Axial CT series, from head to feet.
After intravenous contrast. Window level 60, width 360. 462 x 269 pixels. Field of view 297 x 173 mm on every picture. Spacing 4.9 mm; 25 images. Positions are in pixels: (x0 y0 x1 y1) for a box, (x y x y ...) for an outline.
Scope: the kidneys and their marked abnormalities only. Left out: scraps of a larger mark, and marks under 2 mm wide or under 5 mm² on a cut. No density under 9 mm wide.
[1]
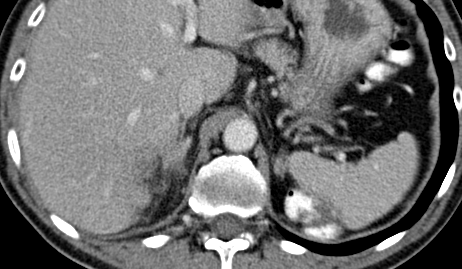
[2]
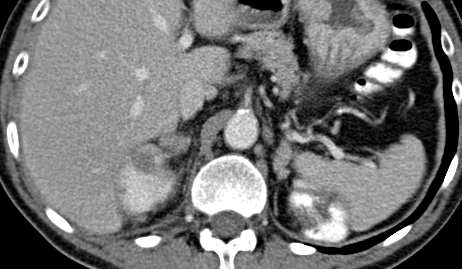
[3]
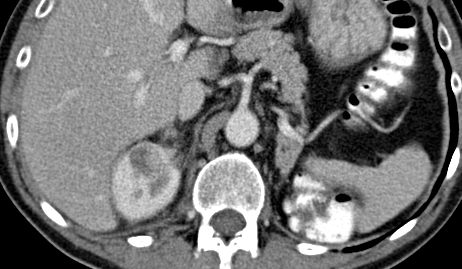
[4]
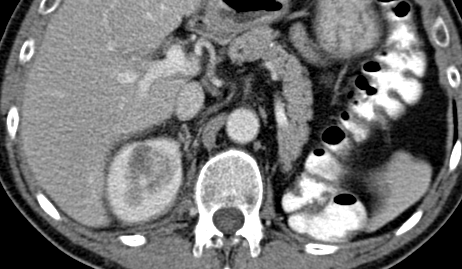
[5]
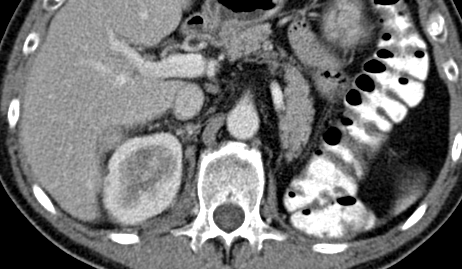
Right kidney: first seen on image 1. Image 1: right kidney (136 185 152 208). Focal abnormality of the right kidney, anterior upper pole, 15 x 14 mm, on images 2 to 5, widest on image 2 at (131 150 156 174); attenuation near 50 HU, lower than the kidney tissue beside it (about 115 HU).
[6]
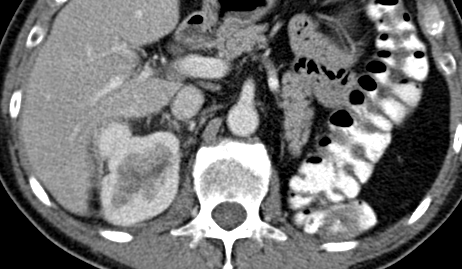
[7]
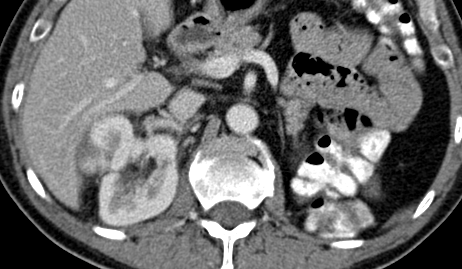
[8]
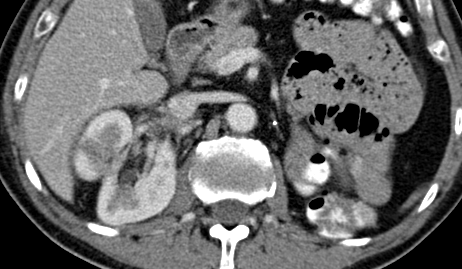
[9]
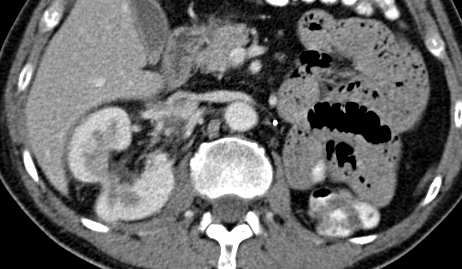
On image 6, right kidney (95 121 181 228).
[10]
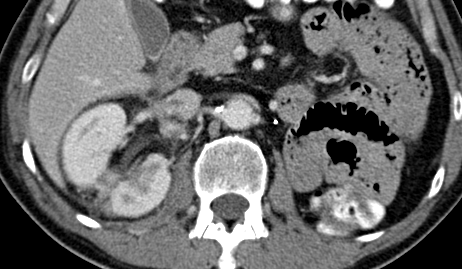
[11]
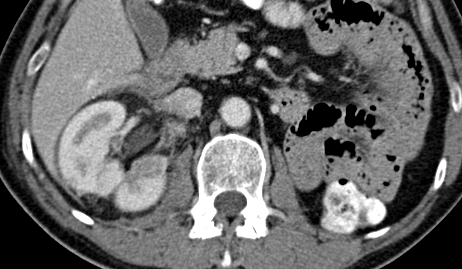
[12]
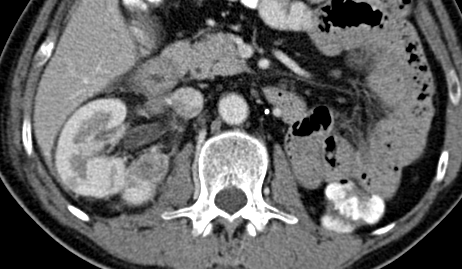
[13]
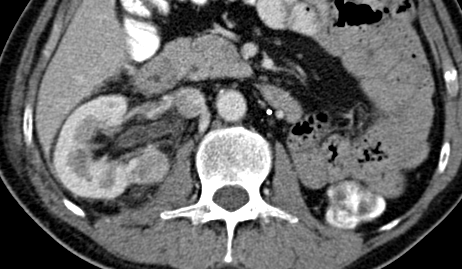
On image 13, right kidney (52 94 144 201). 8 x 8 mm focal abnormality of the right kidney, posterolateral interpolar region, seen from image 11 to 12; on image 12 it is at (63 178 77 192). A further focal abnormality on the right goes on past image 13.
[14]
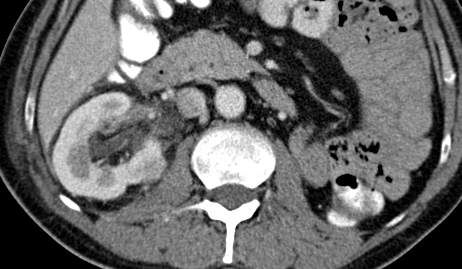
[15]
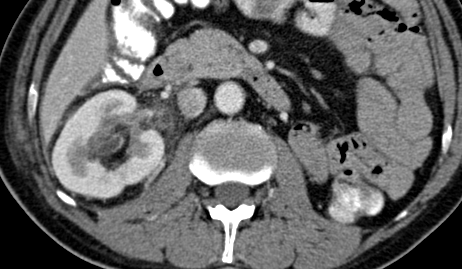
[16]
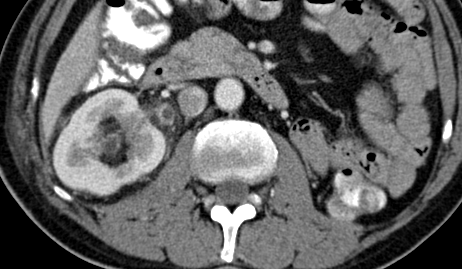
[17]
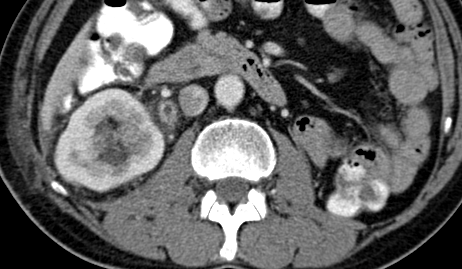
Image 16: right kidney outline (109 88 123 89 129 94 131 94 129 96 133 98 135 94 137 104 139 106 139 121 127 118 124 120 124 122 119 124 118 123 120 120 118 118 109 117 103 119 98 123 96 126 96 152 98 159 102 165 106 168 123 167 128 163 130 155 141 157 146 156 150 150 154 148 154 144 151 136 148 133 139 133 141 127 144 124 146 125 148 123 149 126 151 123 153 129 156 129 163 134 163 138 166 142 166 150 161 162 154 165 145 174 139 175 129 185 125 185 119 191 116 191 111 194 95 195 89 192 88 190 79 190 82 189 76 187 68 187 64 185 57 176 55 166 52 163 52 156 57 140 63 131 70 125 70 120 73 115 98 92 107 90). 24 x 19 mm focal abnormality of the right kidney, medial interpolar region, on images 10 to 14, widest on image 13 at (135 150 169 185); about 90 HU inside. Another focal abnormality on the right continues beyond image 17.
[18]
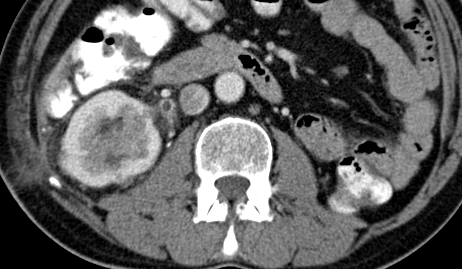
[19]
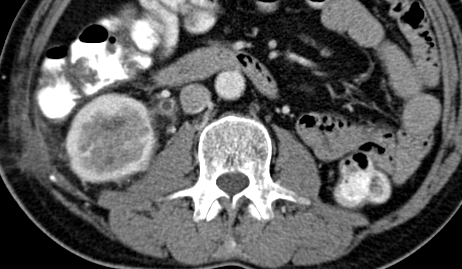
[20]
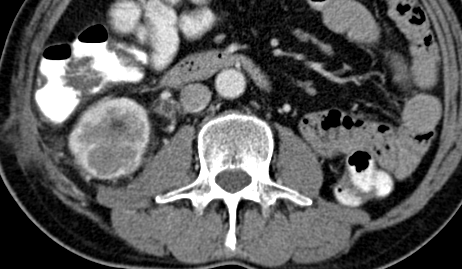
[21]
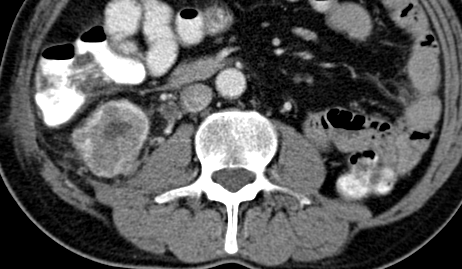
Image 20: right kidney (69 96 152 181). A focal abnormality on the right continues beyond image 21. Right kidney: last seen on image 21.
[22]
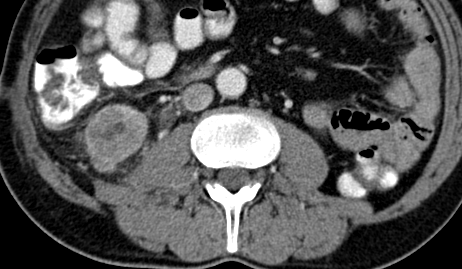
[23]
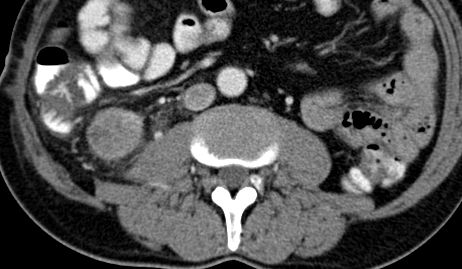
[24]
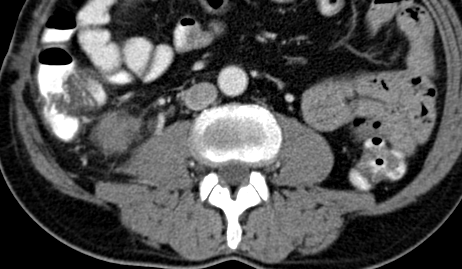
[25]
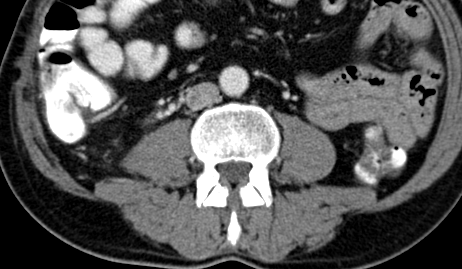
Focal abnormality of the right kidney, from the lower pole to the interpolar region, 47 x 46 mm, on images 14 to 24, widest on image 21 at outline (106 105 117 105 137 113 136 114 138 116 142 116 144 118 146 127 144 133 142 134 143 141 138 152 138 156 134 162 130 162 122 170 117 171 117 173 112 176 102 177 94 171 89 162 88 157 90 155 88 152 92 148 91 144 88 141 86 141 83 144 78 145 76 143 75 136 73 134 75 134 79 130 88 130 92 127 91 126 95 125 102 116 102 112); about 60 HU inside, lower than the kidney tissue beside it (about 120 HU).
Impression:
Right kidney: about 11.5 cm long, about 200 mL of kidney tissue, four marked focal abnormalities seen on these images.
The left renal fossa holds no kidney.